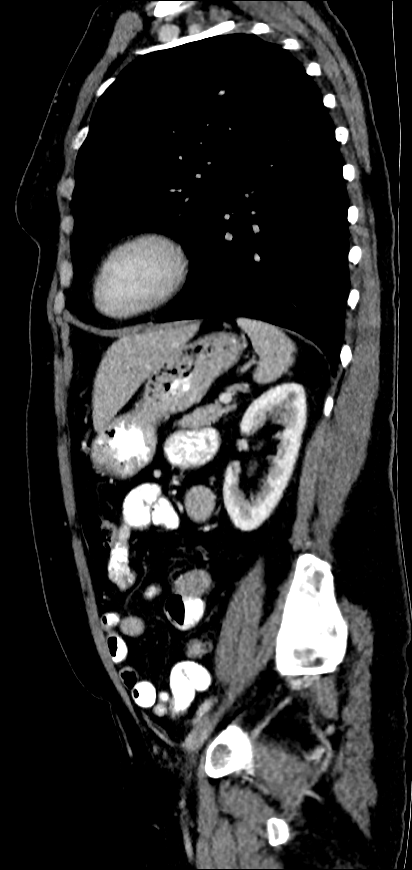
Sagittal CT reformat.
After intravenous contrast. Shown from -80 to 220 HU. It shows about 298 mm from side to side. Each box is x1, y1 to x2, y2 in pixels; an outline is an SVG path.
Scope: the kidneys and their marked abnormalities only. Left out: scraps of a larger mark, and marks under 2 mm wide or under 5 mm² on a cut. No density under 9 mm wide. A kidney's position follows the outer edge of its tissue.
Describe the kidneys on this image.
Left kidney tissue: outline M288 382L299 384L302 387L306 398V422L302 434L301 444L295 457L293 469L291 471L288 483L274 510L257 528L251 530H243L238 528L235 524L224 504L223 485L226 473L228 468L231 467L235 477L239 480L241 490L244 495L247 498H248L254 492L256 487L261 485L273 472L275 468L273 462L277 458L276 455L280 453V451L278 449L281 438L280 432L285 428V427L283 425L273 422L270 419H268L263 424L262 427L255 432H243L241 429V424L244 415L254 401L261 397L270 389Z.
No focal abnormality is marked in the left kidney on this image.